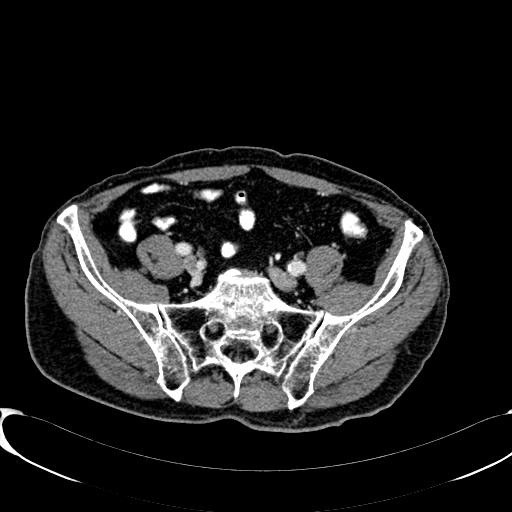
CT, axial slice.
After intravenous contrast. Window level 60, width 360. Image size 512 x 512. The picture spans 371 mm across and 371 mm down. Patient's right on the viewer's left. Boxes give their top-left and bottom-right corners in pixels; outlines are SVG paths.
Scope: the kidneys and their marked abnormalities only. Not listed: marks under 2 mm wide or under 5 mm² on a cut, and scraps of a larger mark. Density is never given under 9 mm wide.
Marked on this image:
The slice lies below the level of the kidneys, by roughly 10 cm; no kidney tissue is cut.